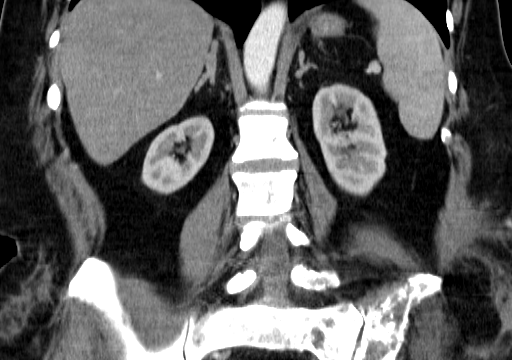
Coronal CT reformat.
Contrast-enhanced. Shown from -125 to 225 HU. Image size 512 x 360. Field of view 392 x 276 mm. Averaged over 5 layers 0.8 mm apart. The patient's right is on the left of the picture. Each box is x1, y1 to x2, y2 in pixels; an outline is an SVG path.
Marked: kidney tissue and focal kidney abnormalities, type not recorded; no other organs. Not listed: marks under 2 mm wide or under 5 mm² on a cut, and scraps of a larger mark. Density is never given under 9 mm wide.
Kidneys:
Right kidney tissue: outline M193 117H207L209 118L213 126L214 141L208 158L197 174L184 187L173 194H159L147 187L143 181L142 171L147 151L157 135L172 125H178L184 120Z. Left kidney tissue: outline M338 83L357 88L367 96L373 103L378 116L379 124L381 126L382 137L386 146L385 169L383 176L380 180L375 183L370 191L364 195L352 194L340 187L336 183L335 179L327 168L322 148L315 135L316 134L313 125V102L315 96L321 88Z.
No lesion is recorded in either kidney on this cut.